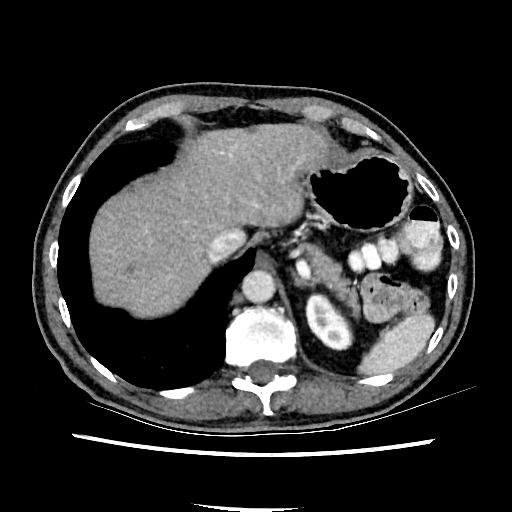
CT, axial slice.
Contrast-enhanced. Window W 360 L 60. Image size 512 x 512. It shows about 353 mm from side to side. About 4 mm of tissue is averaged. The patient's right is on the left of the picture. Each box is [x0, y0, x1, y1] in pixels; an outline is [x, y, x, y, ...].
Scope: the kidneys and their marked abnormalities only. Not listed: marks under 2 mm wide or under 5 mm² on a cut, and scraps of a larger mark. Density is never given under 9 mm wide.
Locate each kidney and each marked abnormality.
No right kidney on this image. The left renal parenchyma is at [304, 292, 353, 352], cut through its upper third.